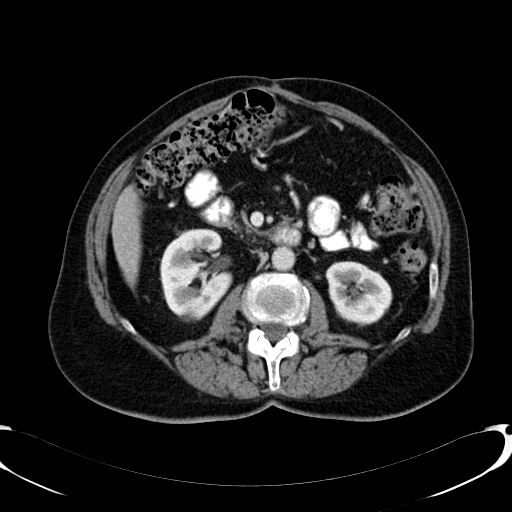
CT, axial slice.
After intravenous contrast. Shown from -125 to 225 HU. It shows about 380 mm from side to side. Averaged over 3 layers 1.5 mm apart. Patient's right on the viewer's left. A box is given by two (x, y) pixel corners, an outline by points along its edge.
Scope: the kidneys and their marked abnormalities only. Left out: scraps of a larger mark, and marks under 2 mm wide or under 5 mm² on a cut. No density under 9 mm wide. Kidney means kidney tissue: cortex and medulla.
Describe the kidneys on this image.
The right renal parenchyma is at (159, 228)-(231, 322), at the level of its middle third. The left renal parenchyma is at (324, 259)-(394, 327), at the level of its lower third.
Right renal focal abnormality, at (182, 310)-(194, 323); only its edge is cut here.